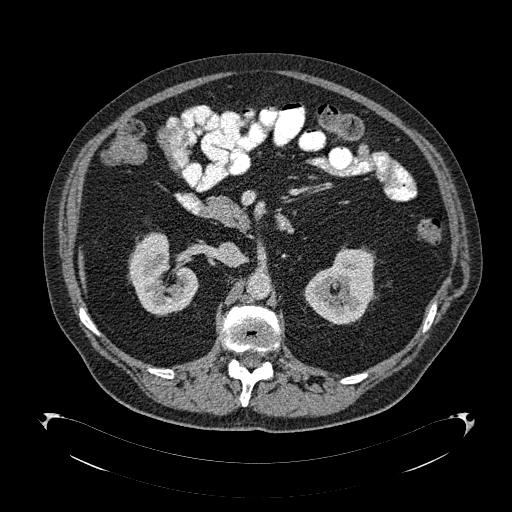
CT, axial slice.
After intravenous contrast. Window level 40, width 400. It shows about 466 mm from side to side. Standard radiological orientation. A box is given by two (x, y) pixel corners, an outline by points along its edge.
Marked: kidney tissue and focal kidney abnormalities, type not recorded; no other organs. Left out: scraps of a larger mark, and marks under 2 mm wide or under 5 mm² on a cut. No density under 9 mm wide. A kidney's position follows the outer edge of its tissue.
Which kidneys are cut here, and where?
Right kidney tissue: outline (154, 232) (160, 232) (164, 234) (168, 239) (169, 270) (165, 273) (162, 273) (159, 278) (160, 294) (162, 294) (163, 297) (163, 295) (166, 298) (170, 297) (171, 287) (177, 283) (176, 272) (179, 267) (187, 267) (191, 269) (197, 281) (197, 289) (191, 301) (183, 309) (168, 315) (158, 315) (147, 312) (138, 299) (135, 292) (135, 287) (130, 282) (128, 276) (129, 265) (137, 247) (144, 239). Left kidney tissue: outline (344, 250) (366, 251) (372, 255) (374, 263) (374, 293) (370, 303) (366, 308) (364, 315) (348, 324) (337, 324) (327, 320) (312, 307) (305, 297) (305, 289) (317, 274) (321, 271) (331, 268) (335, 264) (337, 255).
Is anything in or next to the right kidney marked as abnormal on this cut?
None to list on this cut.
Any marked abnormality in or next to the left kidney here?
No. No focal abnormality is marked in the left kidney on this image.